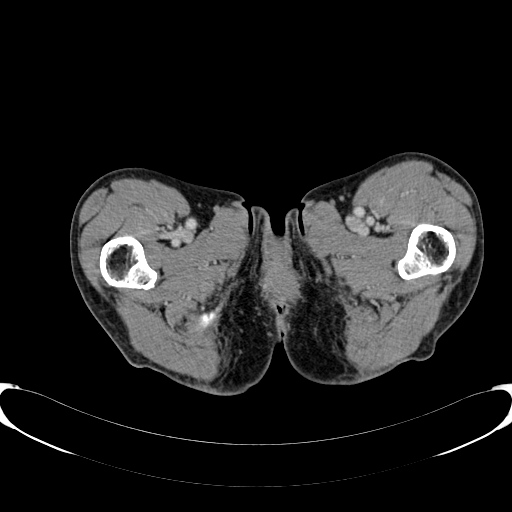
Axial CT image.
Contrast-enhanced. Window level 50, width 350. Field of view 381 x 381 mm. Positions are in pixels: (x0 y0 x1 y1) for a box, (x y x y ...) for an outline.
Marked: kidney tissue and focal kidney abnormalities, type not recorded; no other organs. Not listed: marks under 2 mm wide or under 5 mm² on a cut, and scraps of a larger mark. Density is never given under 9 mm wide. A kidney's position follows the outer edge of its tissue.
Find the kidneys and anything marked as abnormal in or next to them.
No kidney is on this slice, which lies about 20 cm below the level of the kidneys.